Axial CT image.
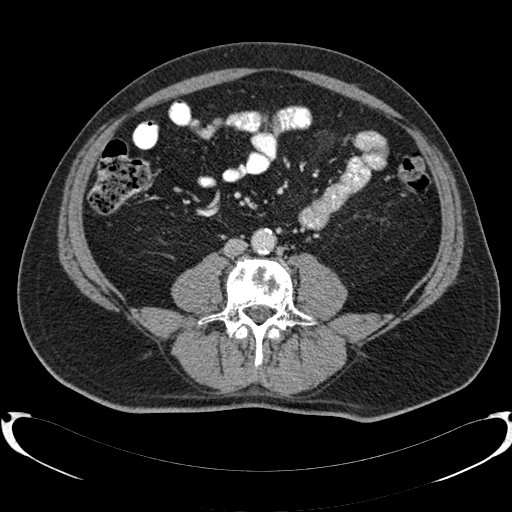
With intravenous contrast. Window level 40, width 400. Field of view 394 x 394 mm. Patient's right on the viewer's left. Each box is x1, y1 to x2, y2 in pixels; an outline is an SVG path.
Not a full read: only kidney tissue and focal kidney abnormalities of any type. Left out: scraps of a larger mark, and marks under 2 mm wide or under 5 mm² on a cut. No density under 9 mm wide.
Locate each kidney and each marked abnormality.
This slice is less than 3 cm below the level of the kidneys and shows no kidney.